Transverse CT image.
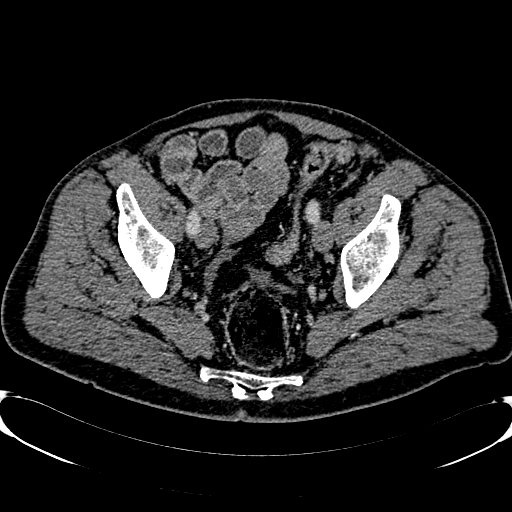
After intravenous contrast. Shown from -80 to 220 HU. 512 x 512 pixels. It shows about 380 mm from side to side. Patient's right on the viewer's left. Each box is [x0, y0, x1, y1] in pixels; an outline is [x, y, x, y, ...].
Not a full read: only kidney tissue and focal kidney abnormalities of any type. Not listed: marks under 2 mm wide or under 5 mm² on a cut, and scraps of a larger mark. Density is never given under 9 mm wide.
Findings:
No kidney is on this slice, which lies about 12 cm below the level of the kidneys.